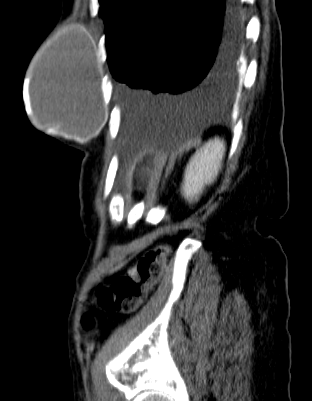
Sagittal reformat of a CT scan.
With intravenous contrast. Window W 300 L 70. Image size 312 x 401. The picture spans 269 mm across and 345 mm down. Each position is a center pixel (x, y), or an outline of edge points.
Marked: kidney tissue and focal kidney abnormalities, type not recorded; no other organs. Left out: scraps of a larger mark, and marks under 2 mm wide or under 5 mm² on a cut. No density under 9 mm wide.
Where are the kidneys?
Left kidney tissue: outline (217, 137) (223, 138) (226, 142) (226, 154) (223, 166) (218, 174) (217, 180) (209, 185) (196, 201) (184, 200) (182, 196) (181, 185) (185, 177) (185, 171) (190, 158) (204, 142) (209, 139).
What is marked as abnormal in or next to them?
No lesion is recorded in the left kidney on this cut.